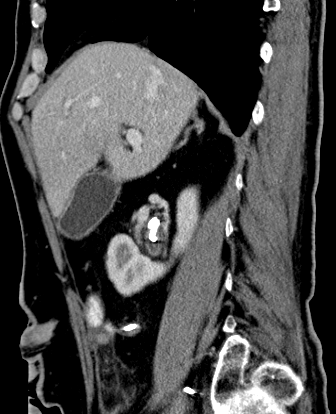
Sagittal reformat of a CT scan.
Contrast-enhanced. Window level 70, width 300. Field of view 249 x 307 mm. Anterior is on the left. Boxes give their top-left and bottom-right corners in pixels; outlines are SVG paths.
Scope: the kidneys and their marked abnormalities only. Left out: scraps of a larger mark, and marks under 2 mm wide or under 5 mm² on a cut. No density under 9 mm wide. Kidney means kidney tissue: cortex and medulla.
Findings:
Right kidney tissue: in two parts, outline M117 235L128 236L135 244L138 253L143 257L149 258L151 262L164 263L167 267L162 276L153 282L147 284L140 291L131 296H124L116 289L115 285L109 276L106 264L108 260V247L112 239Z and outline M190 187L195 188L198 193L199 206L197 214V222L185 246L180 251L176 252L174 251V243L178 233V198L184 189Z.
5 x 4 mm lesion of the right kidney, anterior part, at x1=102 y1=253 x2=110 y2=262.